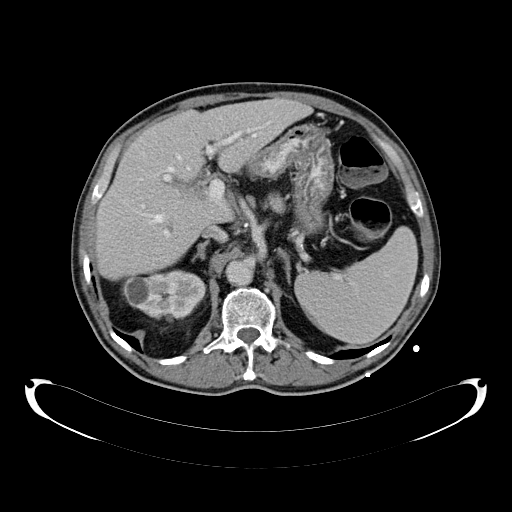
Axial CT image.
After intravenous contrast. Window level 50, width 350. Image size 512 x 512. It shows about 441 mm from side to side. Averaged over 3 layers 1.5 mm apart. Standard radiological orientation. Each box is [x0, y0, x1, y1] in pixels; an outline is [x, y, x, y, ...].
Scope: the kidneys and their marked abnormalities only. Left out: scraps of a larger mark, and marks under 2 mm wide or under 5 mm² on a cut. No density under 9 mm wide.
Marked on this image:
Right kidney tissue: outline [170, 270, 184, 270, 192, 274, 195, 274, 205, 283, 206, 295, 204, 299, 197, 310, 192, 311, 192, 313, 187, 317, 180, 320, 175, 319, 171, 314, 165, 313, 164, 315, 157, 318, 150, 317, 132, 307, 126, 301, 125, 297, 121, 292, 122, 283, 126, 279, 135, 276, 127, 286, 127, 293, 130, 300, 133, 303, 142, 303, 149, 296, 149, 286, 143, 277, 165, 273]. No left kidney on this image.
23 mm lesion of the right kidney, lateral part, at [126, 277, 150, 305]; about 5 HU inside, near water density. Lesion of the right kidney, posterior part, 10 mm, at [164, 313, 175, 325].